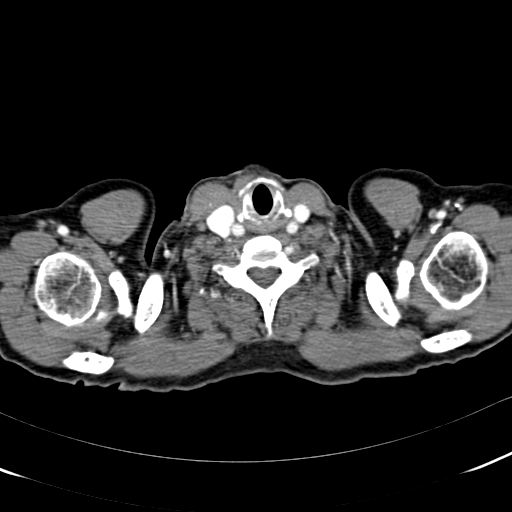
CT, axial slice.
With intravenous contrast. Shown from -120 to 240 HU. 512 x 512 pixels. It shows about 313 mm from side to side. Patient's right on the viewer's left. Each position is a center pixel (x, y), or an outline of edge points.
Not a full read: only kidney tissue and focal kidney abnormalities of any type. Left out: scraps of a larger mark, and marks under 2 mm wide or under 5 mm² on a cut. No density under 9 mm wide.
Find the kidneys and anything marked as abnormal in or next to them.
This slice is roughly 25 cm above the level of the kidneys and shows no kidney.